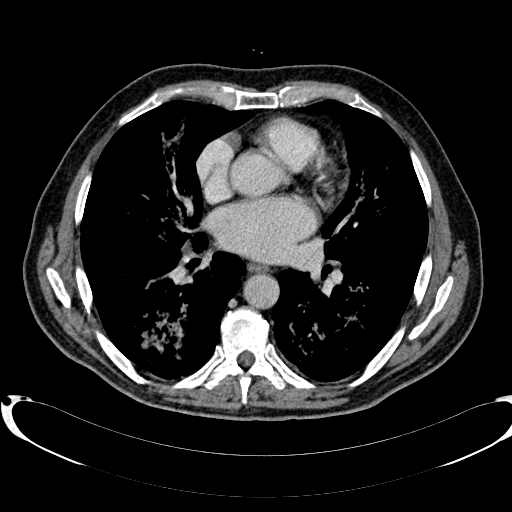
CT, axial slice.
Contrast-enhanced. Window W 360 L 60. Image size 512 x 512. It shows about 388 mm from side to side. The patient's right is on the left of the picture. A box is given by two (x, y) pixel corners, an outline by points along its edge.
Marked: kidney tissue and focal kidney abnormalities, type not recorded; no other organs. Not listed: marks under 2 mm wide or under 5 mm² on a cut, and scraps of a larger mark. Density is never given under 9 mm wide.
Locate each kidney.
No kidney is on this slice, which lies roughly 15 cm above the level of the kidneys.
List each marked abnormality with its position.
None.